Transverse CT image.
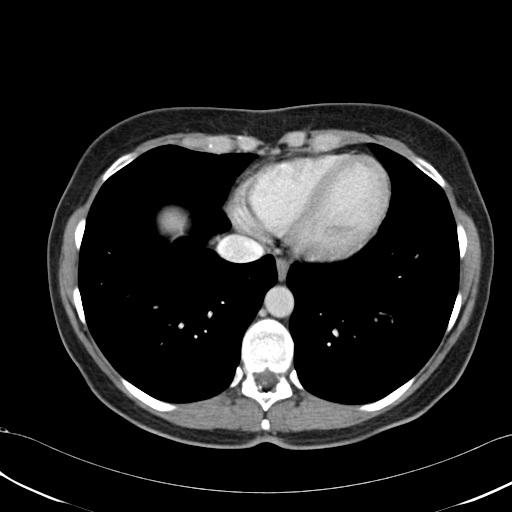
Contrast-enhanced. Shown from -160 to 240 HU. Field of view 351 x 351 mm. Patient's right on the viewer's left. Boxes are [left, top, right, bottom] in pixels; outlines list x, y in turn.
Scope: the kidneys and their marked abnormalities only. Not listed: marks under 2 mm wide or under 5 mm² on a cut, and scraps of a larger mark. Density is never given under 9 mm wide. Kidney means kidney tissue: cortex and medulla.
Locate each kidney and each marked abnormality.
This slice is about 5 cm above the level of the kidneys and shows no kidney.